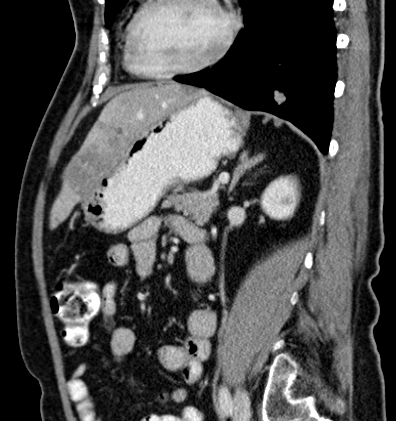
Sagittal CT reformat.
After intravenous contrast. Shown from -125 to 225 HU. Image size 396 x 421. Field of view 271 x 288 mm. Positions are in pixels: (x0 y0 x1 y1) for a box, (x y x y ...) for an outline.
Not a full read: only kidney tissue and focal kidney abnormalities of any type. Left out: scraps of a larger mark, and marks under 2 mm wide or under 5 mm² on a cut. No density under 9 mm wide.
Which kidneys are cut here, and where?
Left kidney tissue: (260 177 303 221).
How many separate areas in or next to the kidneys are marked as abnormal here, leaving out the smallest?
None.
No focal abnormality is marked in the left kidney on this image.